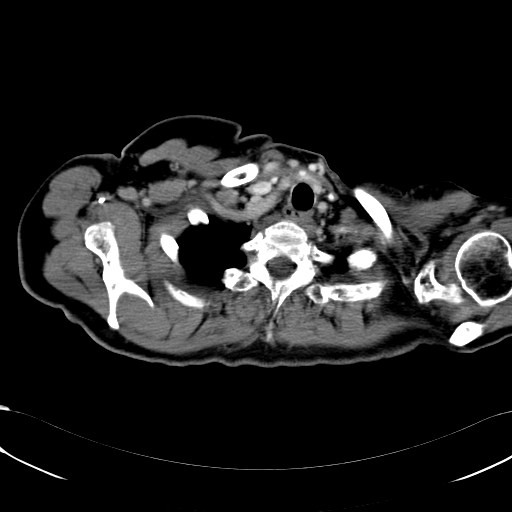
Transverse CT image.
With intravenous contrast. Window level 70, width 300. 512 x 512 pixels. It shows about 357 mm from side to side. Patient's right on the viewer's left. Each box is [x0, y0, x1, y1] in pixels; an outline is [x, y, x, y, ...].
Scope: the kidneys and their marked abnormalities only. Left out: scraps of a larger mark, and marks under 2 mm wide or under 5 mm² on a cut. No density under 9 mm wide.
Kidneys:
The slice lies above the level of the kidneys, by about 27 cm; no kidney tissue is cut.